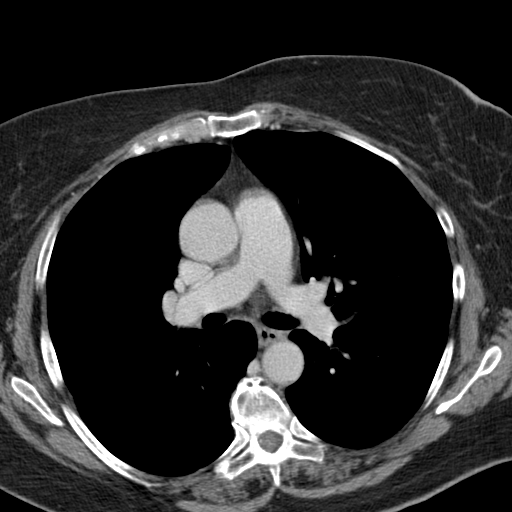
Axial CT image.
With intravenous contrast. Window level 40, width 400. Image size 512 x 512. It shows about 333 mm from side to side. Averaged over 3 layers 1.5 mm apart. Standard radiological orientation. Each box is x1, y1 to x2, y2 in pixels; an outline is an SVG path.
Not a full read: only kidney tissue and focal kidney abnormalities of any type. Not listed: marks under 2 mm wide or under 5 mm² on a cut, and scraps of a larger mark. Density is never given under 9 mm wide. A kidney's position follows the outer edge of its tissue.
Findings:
No kidney is on this slice, which lies roughly 14 cm above the level of the kidneys.